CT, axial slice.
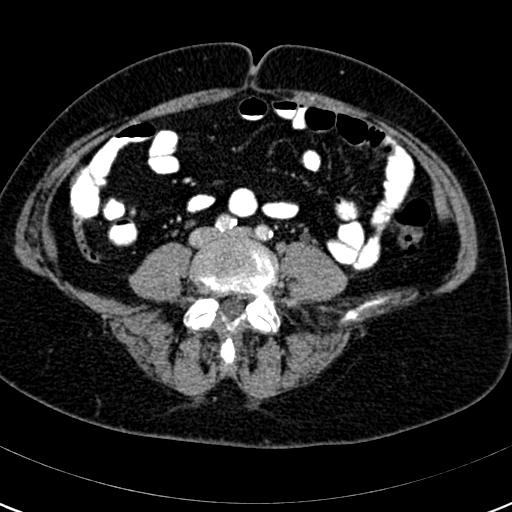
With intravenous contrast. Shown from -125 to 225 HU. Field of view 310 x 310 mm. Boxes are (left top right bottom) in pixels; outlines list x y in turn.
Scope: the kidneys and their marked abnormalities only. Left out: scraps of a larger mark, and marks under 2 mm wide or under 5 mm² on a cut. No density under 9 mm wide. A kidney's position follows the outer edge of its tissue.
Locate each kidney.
The slice lies below the level of the kidneys, by about 6 cm; no kidney tissue is cut.
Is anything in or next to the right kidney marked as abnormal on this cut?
No.
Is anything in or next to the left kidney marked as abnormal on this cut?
No.